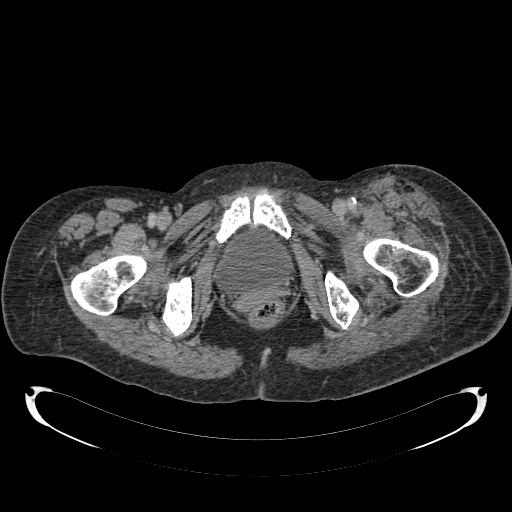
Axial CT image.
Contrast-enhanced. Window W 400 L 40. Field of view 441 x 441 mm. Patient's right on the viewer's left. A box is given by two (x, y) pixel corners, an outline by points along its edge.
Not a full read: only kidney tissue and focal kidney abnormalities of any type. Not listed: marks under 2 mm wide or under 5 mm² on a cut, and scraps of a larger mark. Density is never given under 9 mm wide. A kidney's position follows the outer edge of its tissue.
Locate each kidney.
This slice is about 14 cm below the level of the kidneys and shows no kidney.
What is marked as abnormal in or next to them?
None.